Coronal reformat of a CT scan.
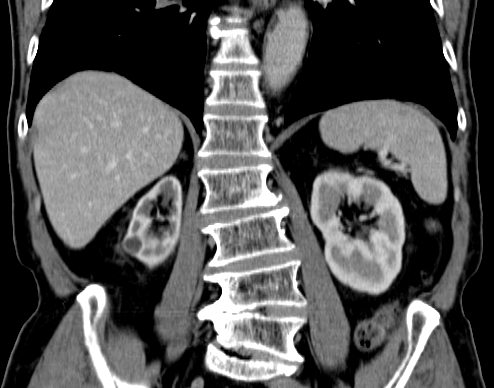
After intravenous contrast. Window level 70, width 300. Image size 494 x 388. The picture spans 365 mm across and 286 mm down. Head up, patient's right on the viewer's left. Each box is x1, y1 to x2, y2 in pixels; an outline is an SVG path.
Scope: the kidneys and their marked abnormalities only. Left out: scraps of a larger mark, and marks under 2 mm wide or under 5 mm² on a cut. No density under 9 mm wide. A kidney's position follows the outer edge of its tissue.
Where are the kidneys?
Right kidney tissue: outline M165 175H176L181 184V228L178 240L165 261L155 268H148L145 264L136 258L142 248V244L134 237H131L125 240L124 239L131 223L135 208L140 199Z. The left renal parenchyma is at x1=309 y1=168 x2=407 y2=297.
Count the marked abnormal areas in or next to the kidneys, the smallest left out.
One.
- Lesion of the right kidney, lateral part, 15 mm, at x1=121 y1=236 x2=144 y2=258; average density 20 HU, lower than the kidney tissue beside it (about 105 HU).
The left kidney shows no marked lesion here.